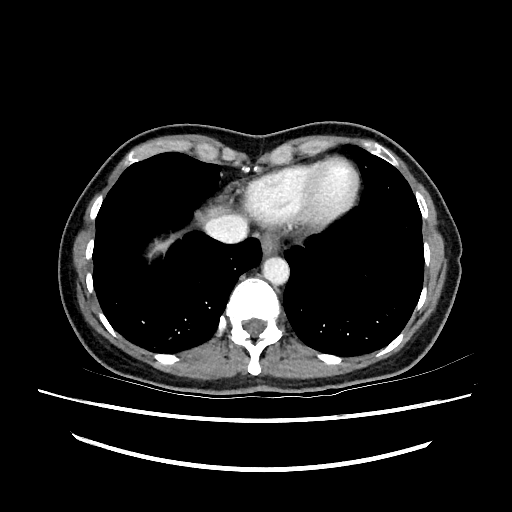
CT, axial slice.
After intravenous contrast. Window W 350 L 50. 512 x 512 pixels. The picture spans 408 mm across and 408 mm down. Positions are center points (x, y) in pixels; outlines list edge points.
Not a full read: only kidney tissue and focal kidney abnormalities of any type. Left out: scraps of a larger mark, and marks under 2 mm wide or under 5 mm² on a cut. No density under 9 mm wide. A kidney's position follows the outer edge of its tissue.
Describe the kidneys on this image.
No kidney is on this slice, which lies roughly 3 cm above the level of the kidneys.